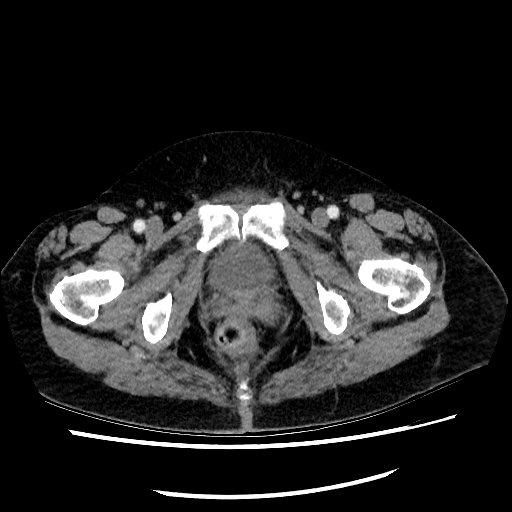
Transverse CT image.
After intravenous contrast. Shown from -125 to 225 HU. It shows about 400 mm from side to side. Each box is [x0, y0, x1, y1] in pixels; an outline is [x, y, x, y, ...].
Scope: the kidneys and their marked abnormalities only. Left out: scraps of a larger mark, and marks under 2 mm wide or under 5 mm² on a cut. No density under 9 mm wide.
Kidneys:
No kidney is on this slice, which lies about 16 cm below the level of the kidneys.